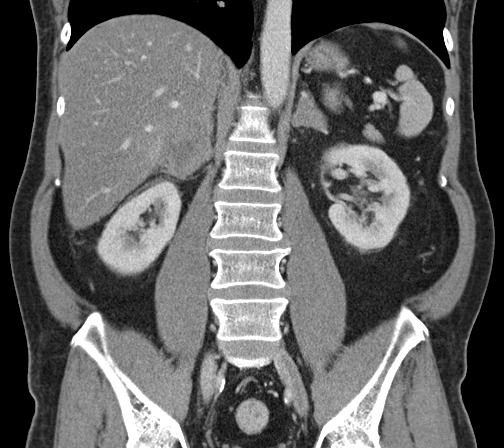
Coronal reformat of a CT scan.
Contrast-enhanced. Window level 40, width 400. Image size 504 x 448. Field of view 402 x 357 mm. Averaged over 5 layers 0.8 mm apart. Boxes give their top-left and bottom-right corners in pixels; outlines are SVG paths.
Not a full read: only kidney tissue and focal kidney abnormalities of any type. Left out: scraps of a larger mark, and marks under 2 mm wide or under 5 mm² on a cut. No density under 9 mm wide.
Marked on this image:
Right kidney tissue: x1=96 y1=179 x2=183 y2=275. Left kidney x1=323 y1=143 x2=412 y2=251.
No focal abnormality is marked in either kidney on this image.